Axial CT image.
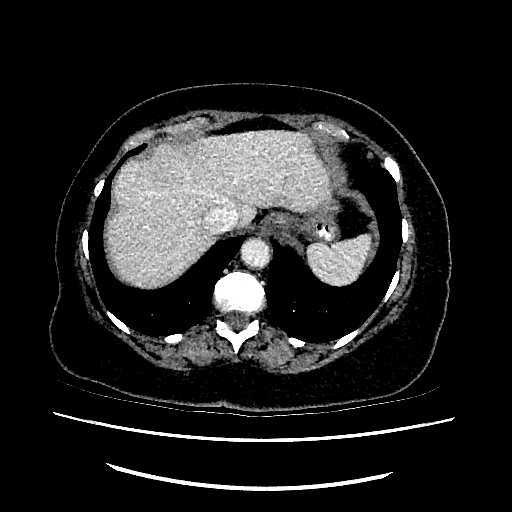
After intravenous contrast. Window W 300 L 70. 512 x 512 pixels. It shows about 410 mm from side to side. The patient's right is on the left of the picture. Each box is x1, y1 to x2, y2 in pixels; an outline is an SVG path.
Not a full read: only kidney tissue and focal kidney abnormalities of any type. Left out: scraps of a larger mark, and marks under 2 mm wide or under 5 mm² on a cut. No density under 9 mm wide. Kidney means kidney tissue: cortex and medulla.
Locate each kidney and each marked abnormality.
The slice lies above the level of the kidneys, by roughly 3 cm; no kidney tissue is cut.